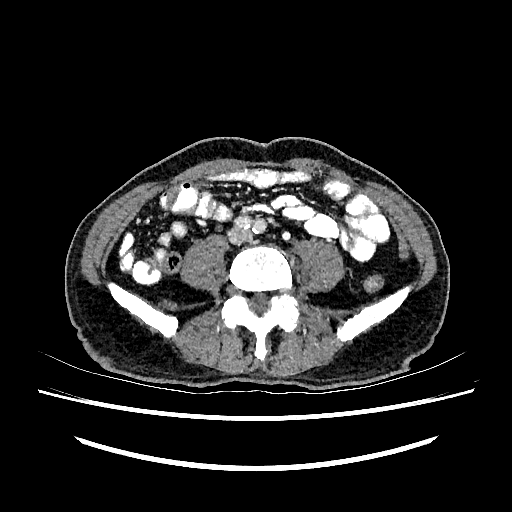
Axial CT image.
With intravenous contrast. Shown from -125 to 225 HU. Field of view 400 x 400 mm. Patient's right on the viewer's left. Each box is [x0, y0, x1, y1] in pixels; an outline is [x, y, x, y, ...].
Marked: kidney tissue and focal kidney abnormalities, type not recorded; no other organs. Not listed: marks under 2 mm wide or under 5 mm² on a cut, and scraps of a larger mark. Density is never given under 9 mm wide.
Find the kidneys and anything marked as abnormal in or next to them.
No kidney is on this slice, which lies roughly 3 cm below the level of the kidneys.